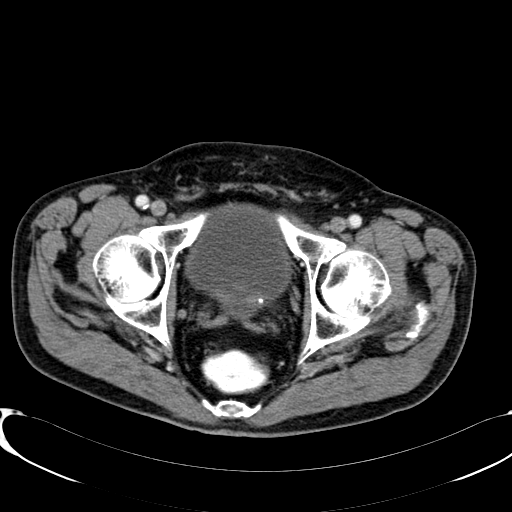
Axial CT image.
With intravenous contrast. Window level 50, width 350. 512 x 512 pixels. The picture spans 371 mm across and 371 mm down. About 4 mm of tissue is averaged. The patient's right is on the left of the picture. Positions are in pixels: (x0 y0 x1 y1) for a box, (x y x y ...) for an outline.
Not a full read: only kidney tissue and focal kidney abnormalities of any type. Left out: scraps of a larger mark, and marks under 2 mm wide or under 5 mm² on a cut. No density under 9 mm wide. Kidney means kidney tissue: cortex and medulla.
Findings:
This slice is roughly 18 cm below the level of the kidneys and shows no kidney.